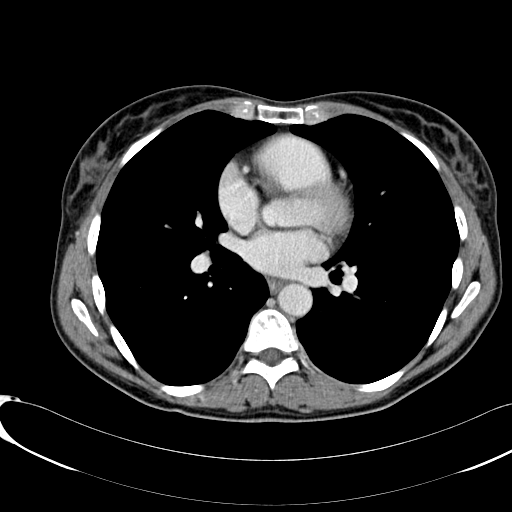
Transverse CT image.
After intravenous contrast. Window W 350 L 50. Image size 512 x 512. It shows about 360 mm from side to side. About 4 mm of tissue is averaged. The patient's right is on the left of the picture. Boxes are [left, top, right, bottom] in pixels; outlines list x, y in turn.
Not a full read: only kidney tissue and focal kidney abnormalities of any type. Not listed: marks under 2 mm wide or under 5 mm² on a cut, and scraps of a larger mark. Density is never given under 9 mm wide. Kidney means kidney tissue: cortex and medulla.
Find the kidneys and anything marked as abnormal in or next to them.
The slice lies above the level of the kidneys, by about 9 cm; no kidney tissue is cut.